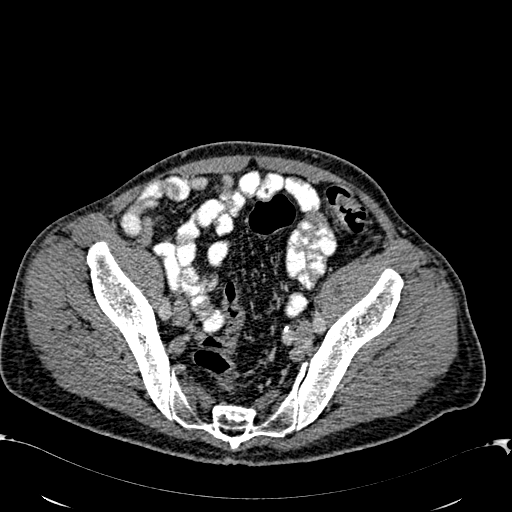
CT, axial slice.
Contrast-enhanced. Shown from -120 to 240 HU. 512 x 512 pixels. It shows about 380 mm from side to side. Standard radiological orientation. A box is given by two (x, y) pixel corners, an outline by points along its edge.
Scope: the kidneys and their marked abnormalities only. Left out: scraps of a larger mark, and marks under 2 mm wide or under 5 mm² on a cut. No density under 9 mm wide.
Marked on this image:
This slice is roughly 5 cm below the level of the kidneys and shows no kidney.